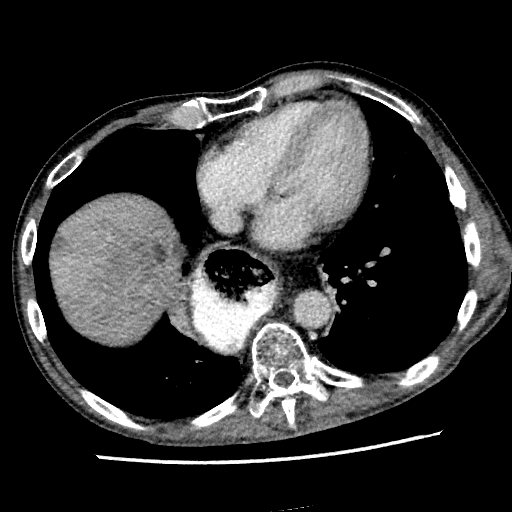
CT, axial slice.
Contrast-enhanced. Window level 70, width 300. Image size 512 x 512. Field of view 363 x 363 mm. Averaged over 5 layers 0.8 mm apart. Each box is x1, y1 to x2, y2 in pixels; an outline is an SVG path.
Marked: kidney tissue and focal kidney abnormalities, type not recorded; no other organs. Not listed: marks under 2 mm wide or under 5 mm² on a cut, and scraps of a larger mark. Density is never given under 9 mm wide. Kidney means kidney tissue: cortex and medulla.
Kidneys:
This slice is about 4 cm above the level of the kidneys and shows no kidney.